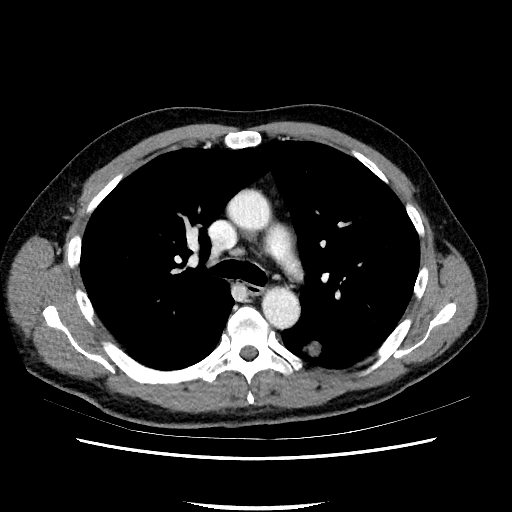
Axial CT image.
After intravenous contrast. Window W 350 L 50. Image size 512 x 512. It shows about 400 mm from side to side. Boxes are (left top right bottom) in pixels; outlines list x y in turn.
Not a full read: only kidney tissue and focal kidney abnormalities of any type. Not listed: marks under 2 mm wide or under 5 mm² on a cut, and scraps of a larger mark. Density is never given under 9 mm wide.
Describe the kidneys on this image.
This slice is roughly 17 cm above the level of the kidneys and shows no kidney.